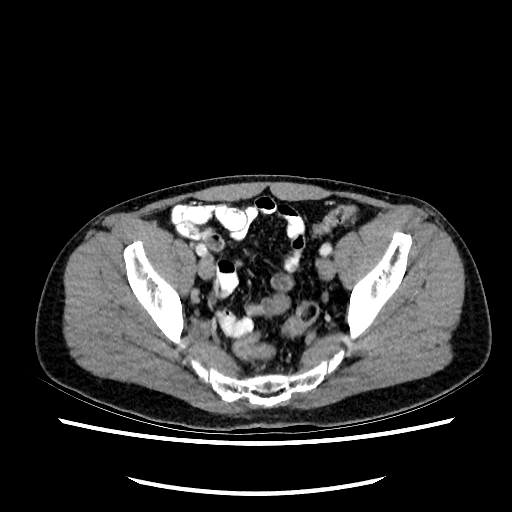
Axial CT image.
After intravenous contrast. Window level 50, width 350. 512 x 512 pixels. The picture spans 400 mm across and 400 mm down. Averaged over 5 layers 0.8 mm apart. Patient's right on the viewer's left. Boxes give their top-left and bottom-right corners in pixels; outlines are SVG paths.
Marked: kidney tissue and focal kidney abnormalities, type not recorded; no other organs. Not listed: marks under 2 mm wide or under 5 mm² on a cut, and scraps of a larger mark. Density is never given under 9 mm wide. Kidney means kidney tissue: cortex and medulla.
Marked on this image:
The slice lies below the level of the kidneys, by about 13 cm; no kidney tissue is cut.